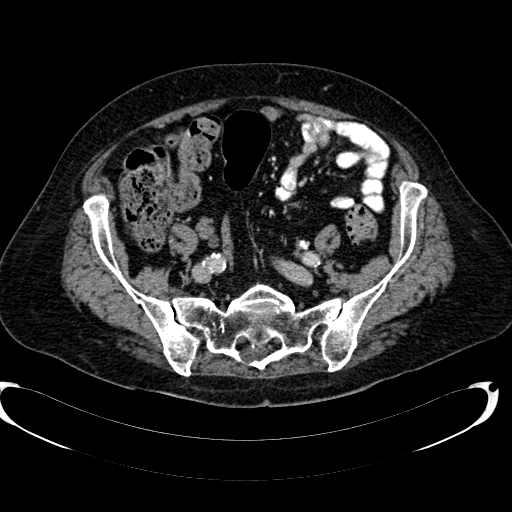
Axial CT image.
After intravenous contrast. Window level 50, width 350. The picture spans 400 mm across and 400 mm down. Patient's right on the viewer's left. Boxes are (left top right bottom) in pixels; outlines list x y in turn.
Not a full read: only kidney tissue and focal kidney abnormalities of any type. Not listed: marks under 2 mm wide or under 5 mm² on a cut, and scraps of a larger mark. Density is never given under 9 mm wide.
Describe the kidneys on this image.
No kidney is on this slice, which lies roughly 4 cm below the level of the kidneys.